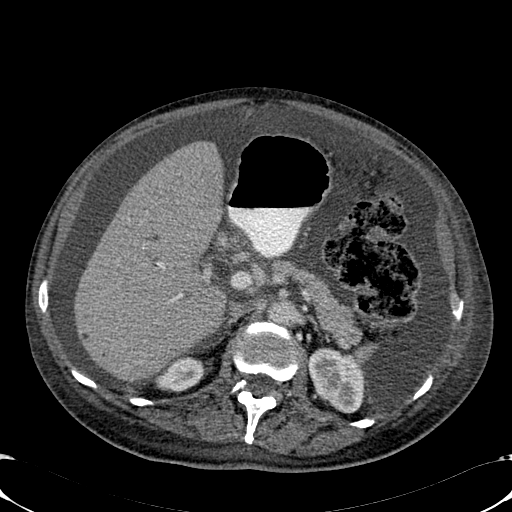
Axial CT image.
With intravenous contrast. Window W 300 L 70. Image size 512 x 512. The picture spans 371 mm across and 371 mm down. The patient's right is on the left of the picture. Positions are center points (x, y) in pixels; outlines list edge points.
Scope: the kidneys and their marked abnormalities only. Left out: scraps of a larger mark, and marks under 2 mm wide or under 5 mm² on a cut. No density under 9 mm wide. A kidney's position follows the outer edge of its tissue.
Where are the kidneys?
Right kidney tissue: outline (186, 357) (192, 357) (193, 359) (200, 362) (203, 366) (204, 374) (200, 381) (192, 388) (185, 389) (181, 392) (163, 391) (162, 389) (157, 388) (157, 378) (161, 374) (165, 373) (167, 368) (171, 364) (177, 362) (178, 360) (185, 359), at the level of its upper third. Left kidney tissue: outline (321, 350) (333, 350) (348, 356) (356, 361) (363, 368) (363, 398) (355, 412) (341, 412) (328, 403) (316, 388) (309, 372) (309, 360) (311, 356); the slice crosses its upper third.
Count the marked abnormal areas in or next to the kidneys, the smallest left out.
None.
No abnormality is recorded in either kidney on this cut.